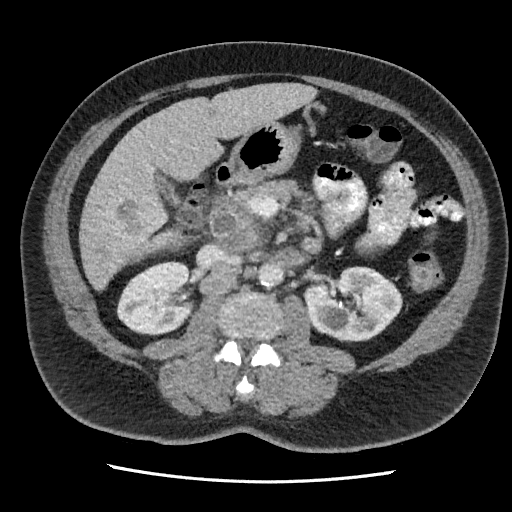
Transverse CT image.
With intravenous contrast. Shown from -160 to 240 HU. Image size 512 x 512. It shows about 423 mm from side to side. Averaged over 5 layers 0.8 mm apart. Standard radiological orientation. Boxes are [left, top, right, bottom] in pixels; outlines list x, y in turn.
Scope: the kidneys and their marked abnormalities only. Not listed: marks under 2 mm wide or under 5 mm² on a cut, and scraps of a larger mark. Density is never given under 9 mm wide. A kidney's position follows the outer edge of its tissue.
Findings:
Right kidney [115, 261, 193, 336]; the slice crosses its mid portion. Left kidney [304, 265, 405, 343], at the level of its mid portion.
Lesion of the left kidney, posteromedial part, 20 x 18 mm, at [323, 307, 348, 331]; attenuation near 25 HU, darker than the nearby kidney tissue (about 125 HU).
No focal abnormality is marked in the right kidney on this image.